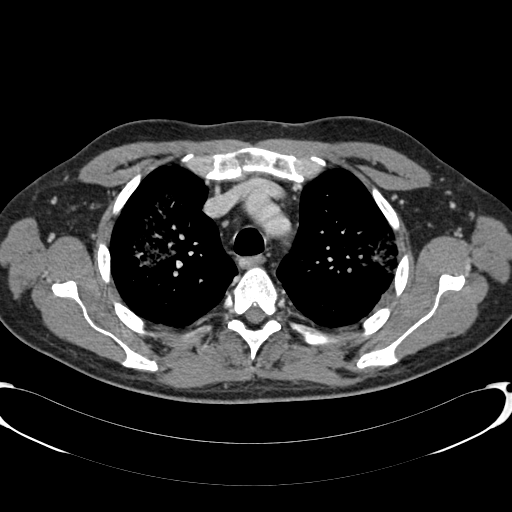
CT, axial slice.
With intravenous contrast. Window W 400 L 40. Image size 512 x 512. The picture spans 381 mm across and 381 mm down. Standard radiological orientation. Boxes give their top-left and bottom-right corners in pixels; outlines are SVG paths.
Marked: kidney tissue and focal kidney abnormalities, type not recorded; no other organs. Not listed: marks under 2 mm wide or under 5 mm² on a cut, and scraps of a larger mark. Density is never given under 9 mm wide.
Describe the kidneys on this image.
The slice lies above the level of the kidneys, by about 18 cm; no kidney tissue is cut.